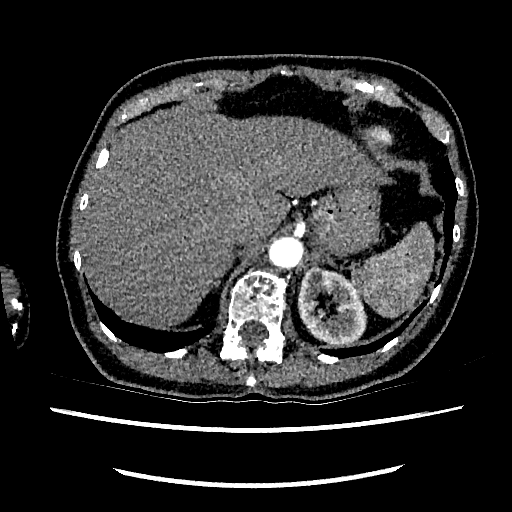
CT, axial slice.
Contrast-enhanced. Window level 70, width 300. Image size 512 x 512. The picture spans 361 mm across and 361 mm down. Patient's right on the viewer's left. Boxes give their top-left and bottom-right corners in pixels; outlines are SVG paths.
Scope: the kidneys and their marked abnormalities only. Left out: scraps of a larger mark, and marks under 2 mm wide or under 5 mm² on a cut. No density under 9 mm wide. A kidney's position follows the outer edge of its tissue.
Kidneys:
No right kidney on this image. Left kidney tissue: outline M313 269L326 270L329 272L337 273L346 279L356 289L366 313V326L362 335L358 339L351 341L350 343H326L314 335L305 324L304 320L300 315L299 298L303 278L308 271Z.
No focal abnormality is marked in the left kidney on this image.